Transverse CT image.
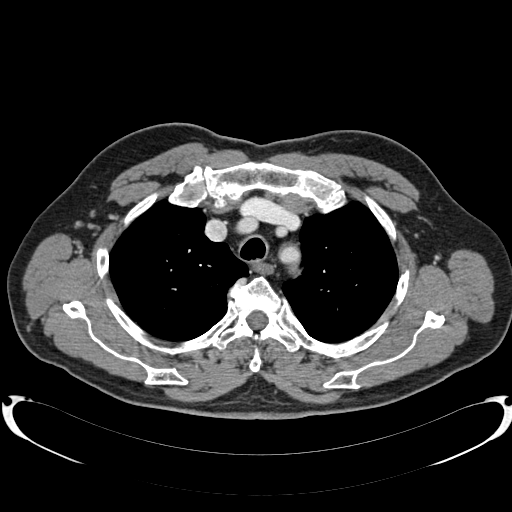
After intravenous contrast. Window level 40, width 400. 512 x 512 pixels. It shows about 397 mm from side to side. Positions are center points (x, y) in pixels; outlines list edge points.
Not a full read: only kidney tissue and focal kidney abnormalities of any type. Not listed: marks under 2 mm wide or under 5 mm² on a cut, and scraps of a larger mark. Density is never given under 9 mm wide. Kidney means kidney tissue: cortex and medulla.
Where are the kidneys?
The slice lies above the level of the kidneys, by about 23 cm; no kidney tissue is cut.
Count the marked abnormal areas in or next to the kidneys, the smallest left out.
None.